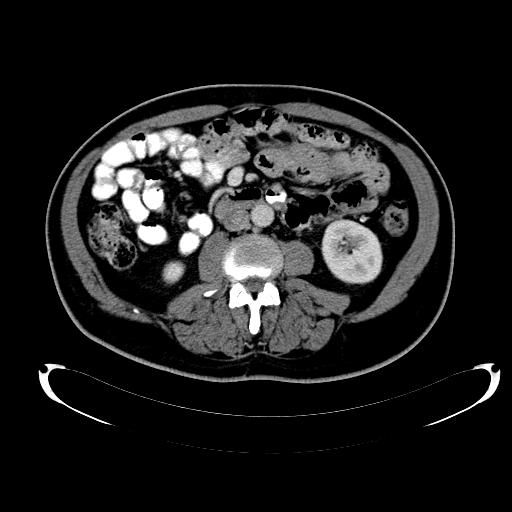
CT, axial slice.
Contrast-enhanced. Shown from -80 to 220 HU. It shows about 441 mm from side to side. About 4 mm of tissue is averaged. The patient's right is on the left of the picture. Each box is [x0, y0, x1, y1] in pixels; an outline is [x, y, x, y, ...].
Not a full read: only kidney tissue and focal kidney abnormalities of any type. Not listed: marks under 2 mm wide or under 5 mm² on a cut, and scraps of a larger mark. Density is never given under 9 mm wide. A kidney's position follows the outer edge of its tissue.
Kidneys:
The right renal parenchyma is at [162, 259, 187, 285]; the slice crosses its lower pole. The left renal parenchyma is at [320, 217, 384, 285].
No focal lesion is recorded in either kidney on this cut.